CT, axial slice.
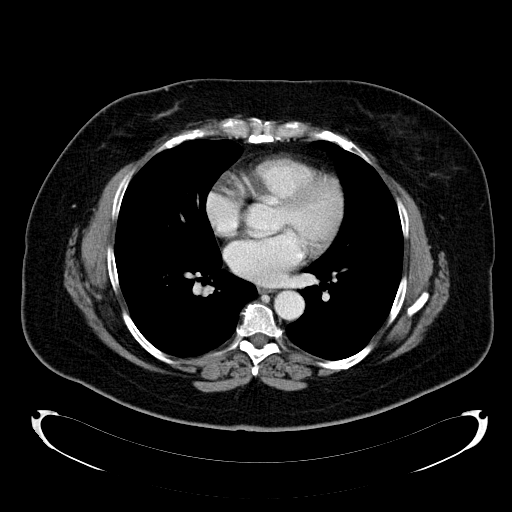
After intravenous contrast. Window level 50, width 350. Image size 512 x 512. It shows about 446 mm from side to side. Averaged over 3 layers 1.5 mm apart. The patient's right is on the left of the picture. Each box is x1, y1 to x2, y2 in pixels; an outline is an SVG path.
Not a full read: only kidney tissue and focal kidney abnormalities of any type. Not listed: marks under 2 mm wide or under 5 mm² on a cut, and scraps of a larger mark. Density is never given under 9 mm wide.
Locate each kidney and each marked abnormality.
No kidney is on this slice, which lies about 13 cm above the level of the kidneys.